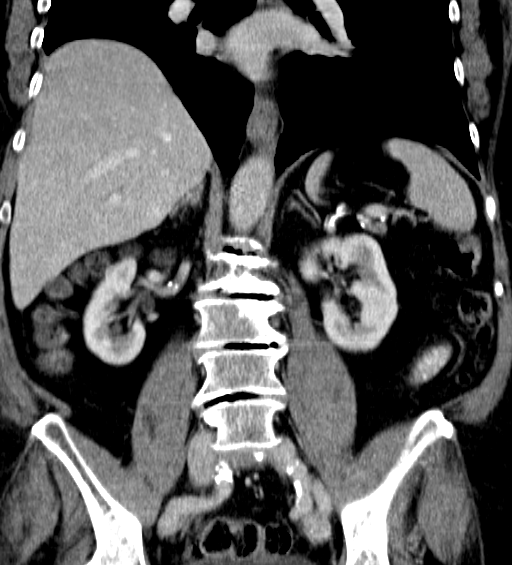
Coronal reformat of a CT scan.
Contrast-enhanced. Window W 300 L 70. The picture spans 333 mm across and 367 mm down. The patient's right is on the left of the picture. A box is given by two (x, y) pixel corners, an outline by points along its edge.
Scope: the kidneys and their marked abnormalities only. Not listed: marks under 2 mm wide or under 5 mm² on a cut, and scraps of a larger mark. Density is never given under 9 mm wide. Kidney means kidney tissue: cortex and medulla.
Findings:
Right kidney tissue: outline (128, 258) (134, 259) (136, 264) (135, 275) (132, 278) (130, 290) (127, 297) (122, 299) (117, 305) (115, 311) (115, 318) (110, 324) (110, 325) (112, 327) (118, 328) (121, 332) (125, 333) (130, 328) (131, 324) (139, 319) (143, 323) (145, 328) (145, 341) (134, 360) (124, 366) (115, 367) (106, 364) (91, 351) (85, 339) (84, 320) (86, 310) (90, 301) (95, 291) (105, 278) (109, 269). Left kidney tissue: in two parts, outline (307, 254) (314, 254) (314, 257) (320, 268) (320, 276) (315, 281) (306, 280) (301, 273) (301, 263) and outline (358, 234) (370, 236) (380, 245) (387, 270) (394, 282) (397, 293) (398, 311) (395, 320) (380, 344) (373, 350) (369, 351) (350, 351) (337, 346) (326, 333) (324, 328) (323, 317) (323, 302) (327, 297) (331, 297) (336, 300) (341, 310) (353, 325) (359, 321) (361, 307) (359, 301) (352, 291) (353, 283) (359, 278) (360, 276) (357, 268) (353, 264) (344, 265) (341, 263) (341, 258) (339, 256) (324, 255) (321, 253) (320, 249) (320, 245) (326, 240) (342, 241) (348, 237).
No focal abnormality is marked in either kidney on this image.